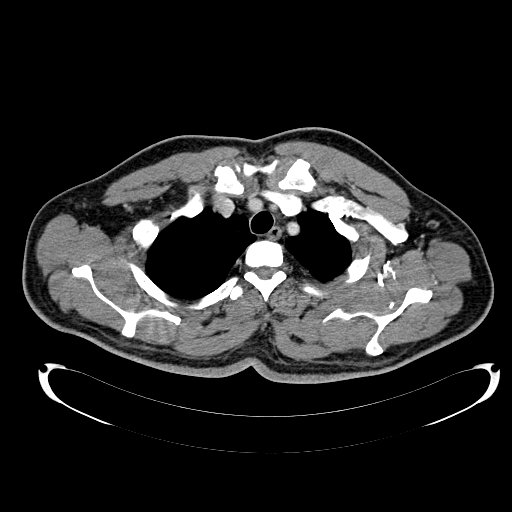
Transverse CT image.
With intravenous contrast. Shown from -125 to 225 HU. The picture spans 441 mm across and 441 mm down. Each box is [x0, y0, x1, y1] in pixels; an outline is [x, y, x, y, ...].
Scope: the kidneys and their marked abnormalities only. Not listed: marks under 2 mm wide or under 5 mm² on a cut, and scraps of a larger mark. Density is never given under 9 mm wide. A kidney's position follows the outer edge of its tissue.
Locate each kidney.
The slice lies above the level of the kidneys, by roughly 21 cm; no kidney tissue is cut.
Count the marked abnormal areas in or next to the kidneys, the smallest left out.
None.